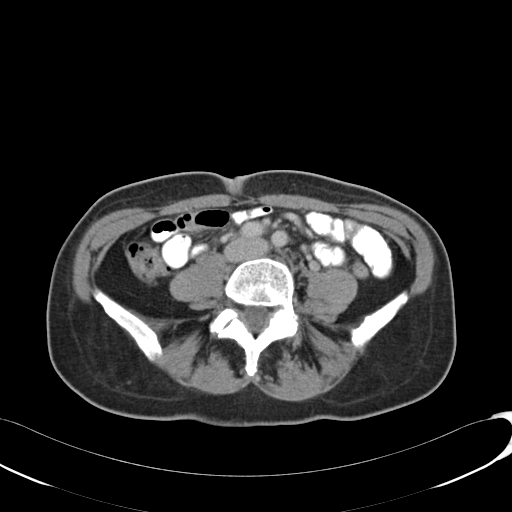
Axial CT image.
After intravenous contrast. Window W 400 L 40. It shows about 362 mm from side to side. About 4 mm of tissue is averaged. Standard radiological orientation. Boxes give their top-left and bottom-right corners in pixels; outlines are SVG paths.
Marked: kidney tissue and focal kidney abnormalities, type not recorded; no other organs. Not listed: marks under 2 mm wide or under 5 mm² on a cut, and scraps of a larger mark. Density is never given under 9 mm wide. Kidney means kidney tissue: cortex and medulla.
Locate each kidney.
No kidney is on this slice, which lies about 4 cm below the level of the kidneys.
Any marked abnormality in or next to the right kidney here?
No.
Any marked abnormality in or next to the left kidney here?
No.